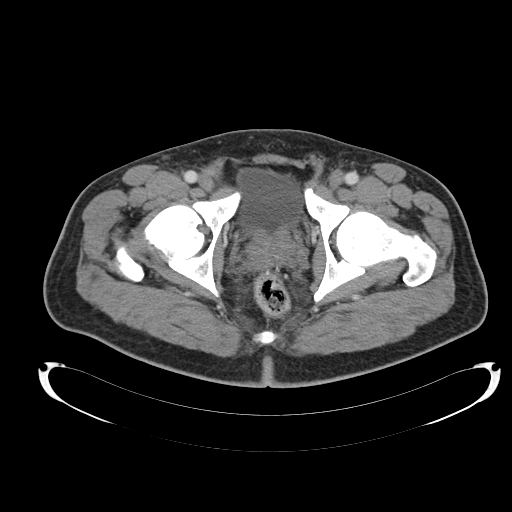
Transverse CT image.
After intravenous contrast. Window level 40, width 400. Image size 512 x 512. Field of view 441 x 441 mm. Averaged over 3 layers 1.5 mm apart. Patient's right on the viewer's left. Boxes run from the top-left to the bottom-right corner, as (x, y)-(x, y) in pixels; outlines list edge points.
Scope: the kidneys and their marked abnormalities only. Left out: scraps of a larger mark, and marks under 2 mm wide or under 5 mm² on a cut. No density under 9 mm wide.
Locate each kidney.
No kidney is on this slice, which lies roughly 17 cm below the level of the kidneys.
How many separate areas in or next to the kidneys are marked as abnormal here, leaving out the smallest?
None.